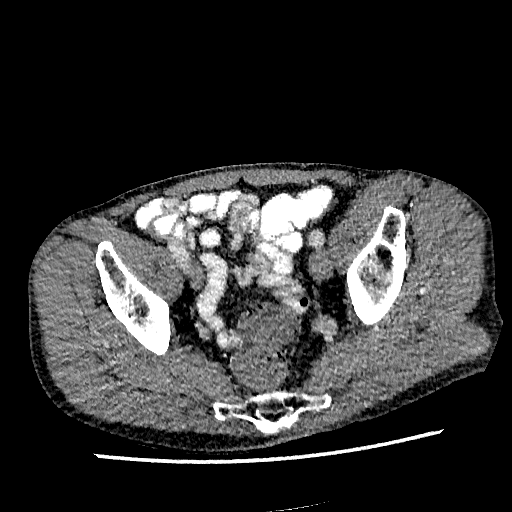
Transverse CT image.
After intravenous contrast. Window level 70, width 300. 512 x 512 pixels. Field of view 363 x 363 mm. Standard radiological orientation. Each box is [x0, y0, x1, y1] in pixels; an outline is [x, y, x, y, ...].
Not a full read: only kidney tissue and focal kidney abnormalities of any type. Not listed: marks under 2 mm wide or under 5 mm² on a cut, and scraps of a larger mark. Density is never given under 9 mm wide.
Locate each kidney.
This slice is about 10 cm below the level of the kidneys and shows no kidney.
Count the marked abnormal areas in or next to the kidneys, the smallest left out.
None.